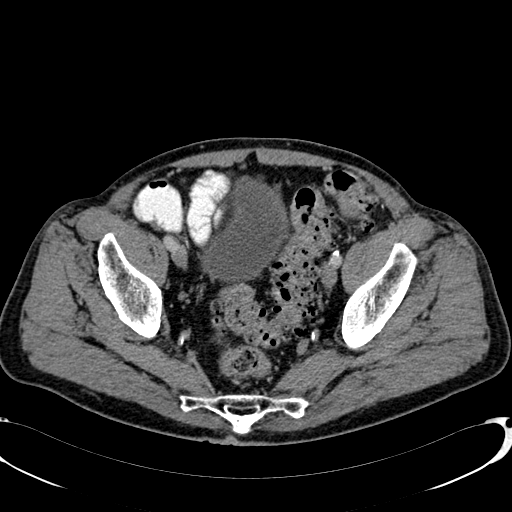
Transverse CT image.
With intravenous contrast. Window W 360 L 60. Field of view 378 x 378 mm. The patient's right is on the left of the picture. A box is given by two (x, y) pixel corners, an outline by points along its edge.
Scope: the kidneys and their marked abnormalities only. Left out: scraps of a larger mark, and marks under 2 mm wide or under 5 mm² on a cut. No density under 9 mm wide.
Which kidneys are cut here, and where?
This slice is about 9 cm below the level of the kidneys and shows no kidney.
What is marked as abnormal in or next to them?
None.